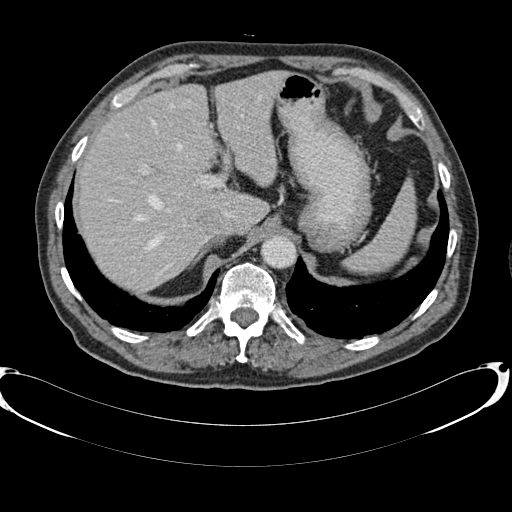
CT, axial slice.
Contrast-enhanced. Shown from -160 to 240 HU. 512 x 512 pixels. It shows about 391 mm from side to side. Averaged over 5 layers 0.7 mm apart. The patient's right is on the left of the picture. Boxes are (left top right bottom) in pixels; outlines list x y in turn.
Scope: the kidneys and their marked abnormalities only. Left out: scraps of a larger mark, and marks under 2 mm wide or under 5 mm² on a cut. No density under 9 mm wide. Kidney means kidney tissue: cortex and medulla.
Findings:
This slice is less than 3 cm above the level of the kidneys and shows no kidney.